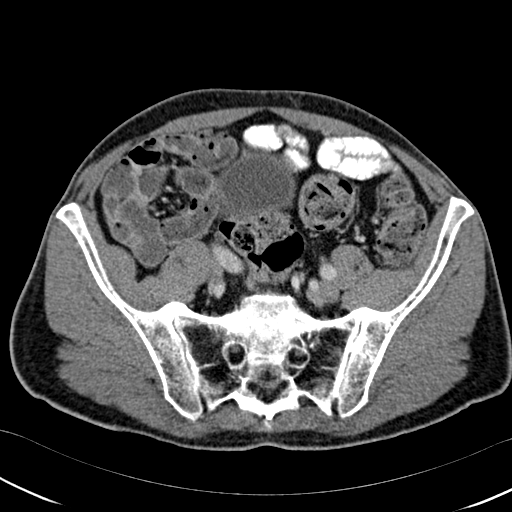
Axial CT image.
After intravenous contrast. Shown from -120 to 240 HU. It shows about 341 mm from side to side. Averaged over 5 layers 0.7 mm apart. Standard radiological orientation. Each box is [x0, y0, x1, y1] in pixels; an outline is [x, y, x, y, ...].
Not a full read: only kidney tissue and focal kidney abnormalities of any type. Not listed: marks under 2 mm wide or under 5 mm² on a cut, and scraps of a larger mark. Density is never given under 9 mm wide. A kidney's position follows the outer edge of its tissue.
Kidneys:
No kidney is on this slice, which lies about 9 cm below the level of the kidneys.